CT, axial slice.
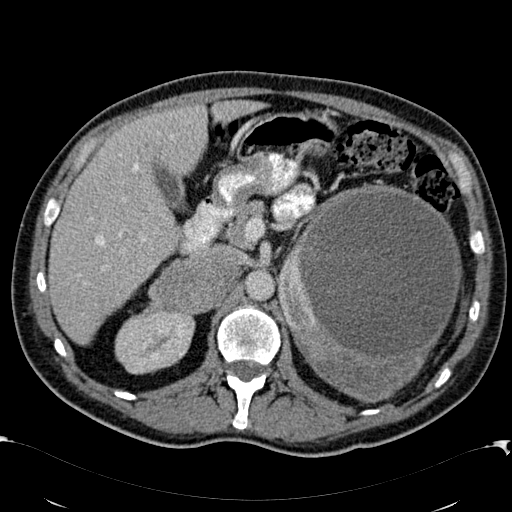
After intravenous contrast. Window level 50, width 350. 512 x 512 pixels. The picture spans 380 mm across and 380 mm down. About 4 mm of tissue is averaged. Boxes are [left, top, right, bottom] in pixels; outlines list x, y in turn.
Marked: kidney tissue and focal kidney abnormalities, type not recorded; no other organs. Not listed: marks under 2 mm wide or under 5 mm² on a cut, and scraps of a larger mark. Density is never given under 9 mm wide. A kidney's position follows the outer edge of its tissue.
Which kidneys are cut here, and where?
The right renal parenchyma is at [114, 312, 197, 376], cut through its upper pole. Left kidney tissue: outline [320, 203, 322, 204, 316, 212, 304, 233, 298, 250, 298, 265, 300, 269, 306, 302, 320, 330, 329, 338, 352, 352, 368, 356, 389, 356, 410, 353, 423, 348, 437, 338, 430, 353, 430, 356, 413, 382, 406, 388, 391, 394, 386, 398, 380, 400, 379, 402, 364, 403, 366, 401, 365, 400, 361, 400, 350, 396, 332, 382, 320, 376, 304, 360, 293, 341, 279, 302, 278, 279, 285, 260, 296, 239, 309, 220, 314, 209].
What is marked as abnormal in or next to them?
The left kidney has a focal lesion of 131 mm, outline [362, 188, 393, 188, 414, 195, 430, 206, 442, 218, 448, 226, 448, 229, 451, 231, 451, 236, 455, 241, 456, 249, 460, 260, 460, 278, 452, 307, 444, 326, 438, 336, 429, 345, 411, 353, 390, 356, 367, 356, 351, 352, 328, 338, 320, 331, 306, 303, 300, 270, 298, 266, 298, 249, 303, 234, 316, 211, 324, 202, 348, 190]; mean about 15 HU, lower than the kidney tissue beside it (about 55 HU).
No focal abnormality is marked in the right kidney on this image.